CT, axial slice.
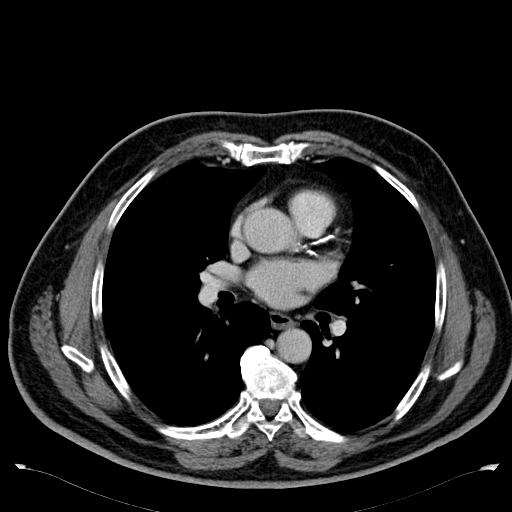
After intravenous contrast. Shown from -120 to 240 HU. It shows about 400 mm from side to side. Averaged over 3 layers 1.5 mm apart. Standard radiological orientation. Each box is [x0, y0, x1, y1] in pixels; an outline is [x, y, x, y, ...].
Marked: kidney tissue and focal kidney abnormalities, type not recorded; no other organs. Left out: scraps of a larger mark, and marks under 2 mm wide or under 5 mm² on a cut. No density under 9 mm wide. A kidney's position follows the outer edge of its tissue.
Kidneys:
This slice is roughly 13 cm above the level of the kidneys and shows no kidney.